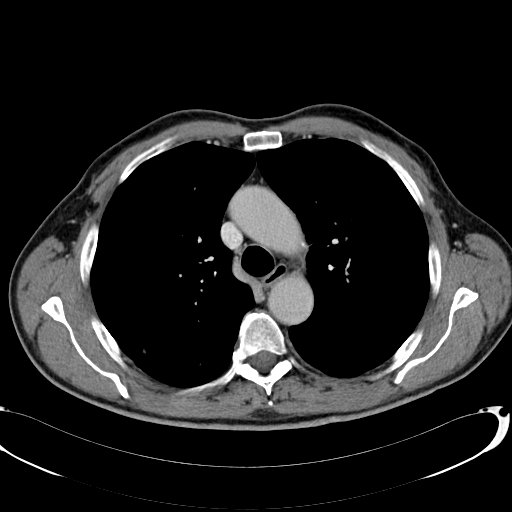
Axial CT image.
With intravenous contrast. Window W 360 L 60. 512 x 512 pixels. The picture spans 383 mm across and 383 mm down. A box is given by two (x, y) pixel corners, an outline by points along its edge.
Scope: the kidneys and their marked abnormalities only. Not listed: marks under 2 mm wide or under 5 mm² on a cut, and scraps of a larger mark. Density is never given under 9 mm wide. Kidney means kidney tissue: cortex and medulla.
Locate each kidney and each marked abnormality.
No kidney is on this slice, which lies about 21 cm above the level of the kidneys.